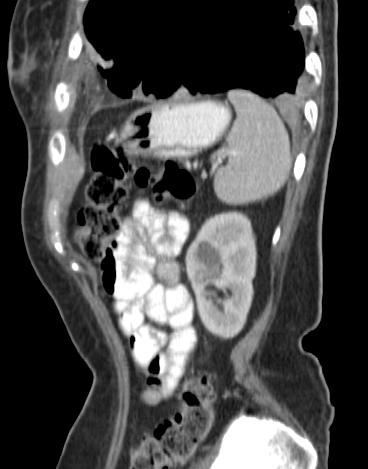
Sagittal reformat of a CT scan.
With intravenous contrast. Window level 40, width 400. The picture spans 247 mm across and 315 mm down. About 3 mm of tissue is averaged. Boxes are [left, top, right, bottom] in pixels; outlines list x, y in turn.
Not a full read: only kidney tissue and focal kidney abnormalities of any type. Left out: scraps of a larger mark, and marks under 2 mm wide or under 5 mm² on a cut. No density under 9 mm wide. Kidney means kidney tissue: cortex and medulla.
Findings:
Left kidney [184, 210, 258, 341].
19 by 13 mm focal abnormality of the left kidney, anterior interpolar region, at [195, 241, 222, 268]; average density 25 HU, hypodense to the adjacent parenchyma (115 HU).